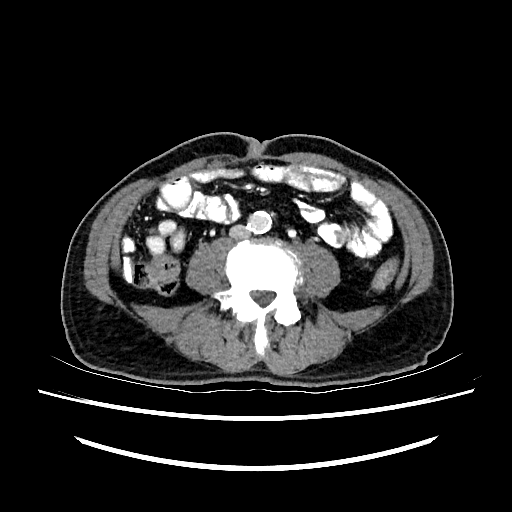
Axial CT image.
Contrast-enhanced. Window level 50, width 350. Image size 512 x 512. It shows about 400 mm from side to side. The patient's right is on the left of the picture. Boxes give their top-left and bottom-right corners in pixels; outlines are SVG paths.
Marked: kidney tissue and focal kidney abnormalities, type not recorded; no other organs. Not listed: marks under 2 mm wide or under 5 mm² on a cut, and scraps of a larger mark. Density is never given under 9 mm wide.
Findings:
The slice lies below the level of the kidneys, by less than 3 cm; no kidney tissue is cut.